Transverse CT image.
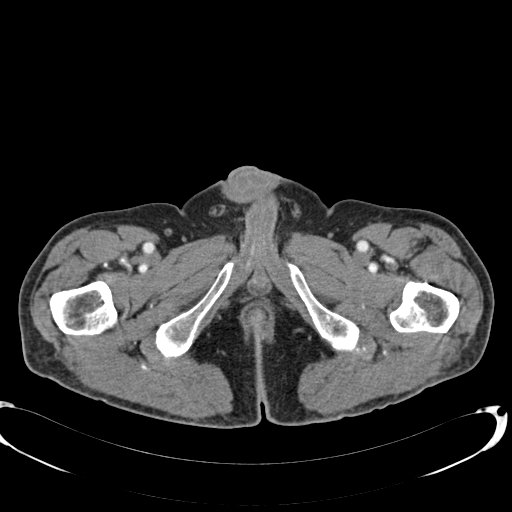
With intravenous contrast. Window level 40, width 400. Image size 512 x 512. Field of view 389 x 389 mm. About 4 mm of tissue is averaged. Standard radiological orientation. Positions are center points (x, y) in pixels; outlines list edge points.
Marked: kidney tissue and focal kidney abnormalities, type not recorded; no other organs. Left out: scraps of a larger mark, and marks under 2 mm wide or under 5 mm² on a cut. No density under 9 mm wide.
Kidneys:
This slice is roughly 23 cm below the level of the kidney and shows no kidney.